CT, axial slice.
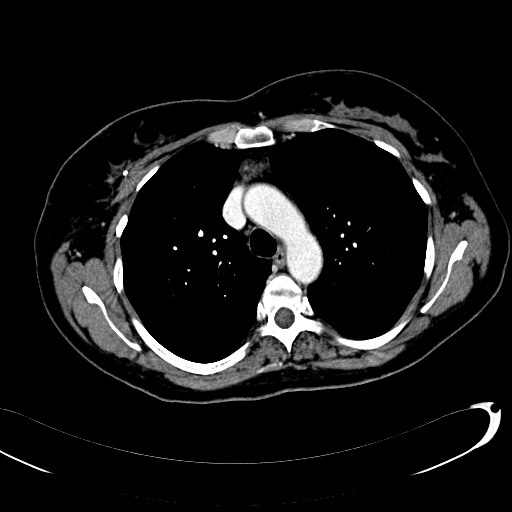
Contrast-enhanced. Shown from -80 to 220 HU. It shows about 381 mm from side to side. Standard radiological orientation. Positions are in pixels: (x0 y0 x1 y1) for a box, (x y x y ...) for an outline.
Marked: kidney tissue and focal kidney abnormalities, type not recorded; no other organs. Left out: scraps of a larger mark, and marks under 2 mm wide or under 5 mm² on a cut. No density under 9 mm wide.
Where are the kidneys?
The slice lies above the level of the kidneys, by roughly 19 cm; no kidney tissue is cut.
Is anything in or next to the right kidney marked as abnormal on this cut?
No.
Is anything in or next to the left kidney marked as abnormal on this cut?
No.